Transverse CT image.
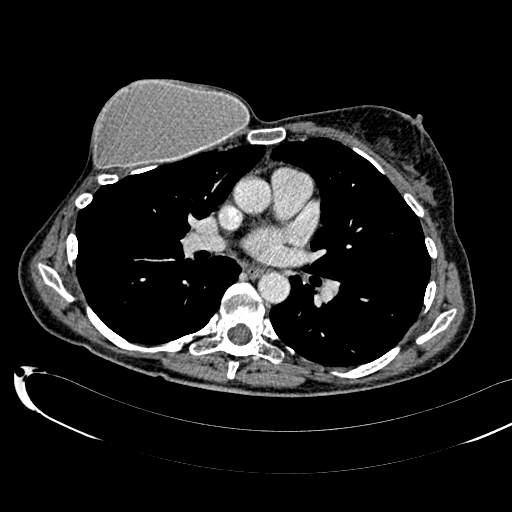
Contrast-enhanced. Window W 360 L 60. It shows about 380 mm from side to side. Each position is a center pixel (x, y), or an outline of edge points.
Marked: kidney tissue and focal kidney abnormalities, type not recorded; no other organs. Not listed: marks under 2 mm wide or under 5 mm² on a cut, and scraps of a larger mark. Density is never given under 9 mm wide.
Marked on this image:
The slice lies above the level of the kidneys, by about 12 cm; no kidney tissue is cut.